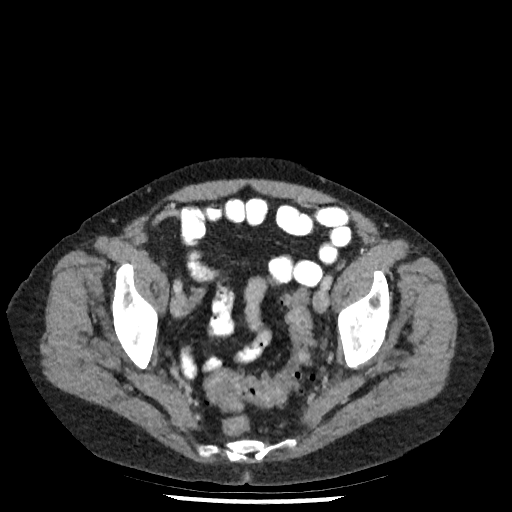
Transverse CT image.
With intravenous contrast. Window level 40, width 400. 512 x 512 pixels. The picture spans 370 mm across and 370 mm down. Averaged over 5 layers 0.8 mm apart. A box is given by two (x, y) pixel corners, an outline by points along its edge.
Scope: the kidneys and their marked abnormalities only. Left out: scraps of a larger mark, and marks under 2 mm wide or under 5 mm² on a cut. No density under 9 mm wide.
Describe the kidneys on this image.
This slice is roughly 10 cm below the level of the kidneys and shows no kidney.